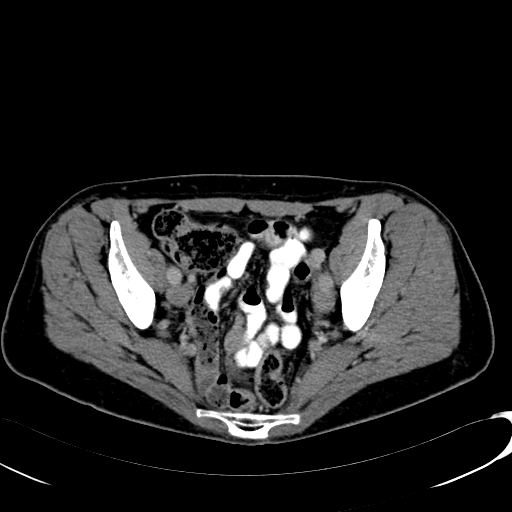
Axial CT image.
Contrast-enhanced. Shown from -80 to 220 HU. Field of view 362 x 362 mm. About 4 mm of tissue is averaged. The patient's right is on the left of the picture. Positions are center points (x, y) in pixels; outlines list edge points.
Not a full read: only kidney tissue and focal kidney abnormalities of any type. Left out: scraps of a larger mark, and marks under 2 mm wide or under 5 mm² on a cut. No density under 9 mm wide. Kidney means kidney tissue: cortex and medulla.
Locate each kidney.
This slice is roughly 14 cm below the level of the kidneys and shows no kidney.
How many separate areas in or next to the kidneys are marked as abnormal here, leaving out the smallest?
None.